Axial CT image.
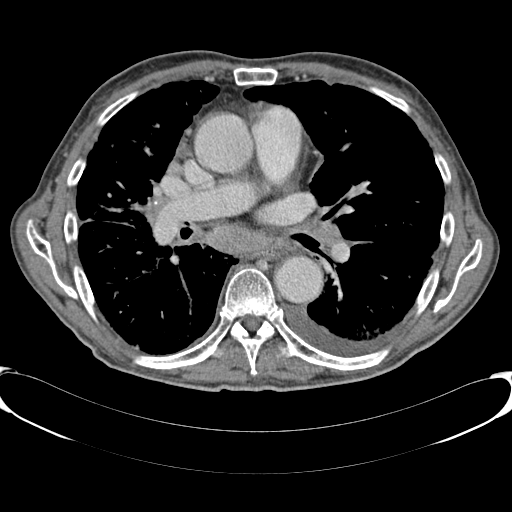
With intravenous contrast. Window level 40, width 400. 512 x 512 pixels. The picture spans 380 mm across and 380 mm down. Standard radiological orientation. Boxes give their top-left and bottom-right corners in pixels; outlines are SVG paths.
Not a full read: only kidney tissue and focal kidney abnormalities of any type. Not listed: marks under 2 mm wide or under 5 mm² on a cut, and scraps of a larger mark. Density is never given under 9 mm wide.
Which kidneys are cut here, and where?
This slice is roughly 13 cm above the level of the kidneys and shows no kidney.
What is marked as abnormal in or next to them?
None.